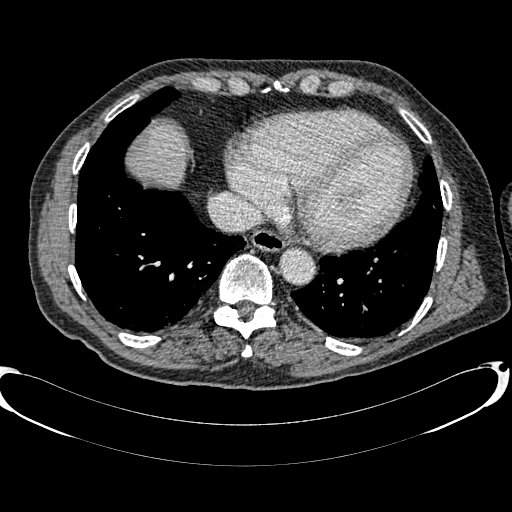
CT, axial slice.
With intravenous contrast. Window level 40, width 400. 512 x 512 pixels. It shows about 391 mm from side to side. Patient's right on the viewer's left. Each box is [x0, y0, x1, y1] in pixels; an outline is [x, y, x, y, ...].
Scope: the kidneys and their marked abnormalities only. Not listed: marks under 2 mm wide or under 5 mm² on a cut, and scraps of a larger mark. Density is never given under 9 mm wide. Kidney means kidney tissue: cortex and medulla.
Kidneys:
The slice lies above the level of the kidneys, by about 7 cm; no kidney tissue is cut.